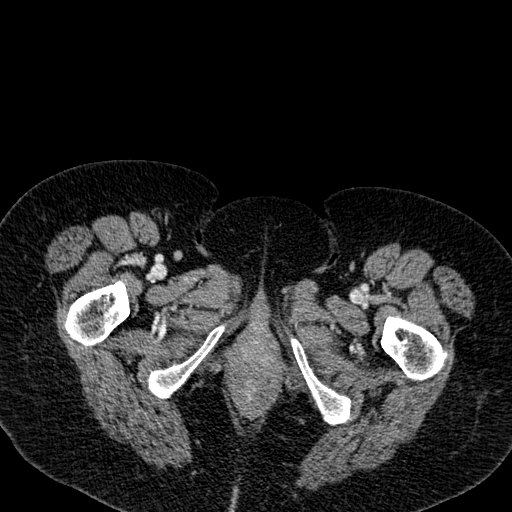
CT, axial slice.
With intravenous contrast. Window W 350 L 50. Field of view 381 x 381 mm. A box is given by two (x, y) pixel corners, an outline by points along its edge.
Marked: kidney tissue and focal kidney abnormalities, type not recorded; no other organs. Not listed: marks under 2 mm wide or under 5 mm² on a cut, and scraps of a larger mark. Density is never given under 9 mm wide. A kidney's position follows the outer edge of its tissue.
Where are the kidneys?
The slice lies below the level of the kidneys, by about 20 cm; no kidney tissue is cut.
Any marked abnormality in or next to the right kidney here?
No.
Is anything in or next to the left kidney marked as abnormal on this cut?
No.